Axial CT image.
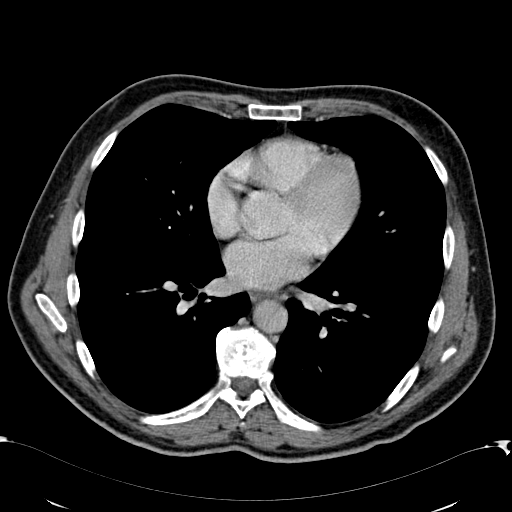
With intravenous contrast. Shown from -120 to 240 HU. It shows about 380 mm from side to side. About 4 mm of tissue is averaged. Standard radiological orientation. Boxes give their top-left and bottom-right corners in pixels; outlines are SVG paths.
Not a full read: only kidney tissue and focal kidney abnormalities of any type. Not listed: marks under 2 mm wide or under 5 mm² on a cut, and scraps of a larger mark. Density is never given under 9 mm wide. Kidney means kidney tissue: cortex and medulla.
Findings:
The slice lies above the level of the kidneys, by roughly 9 cm; no kidney tissue is cut.